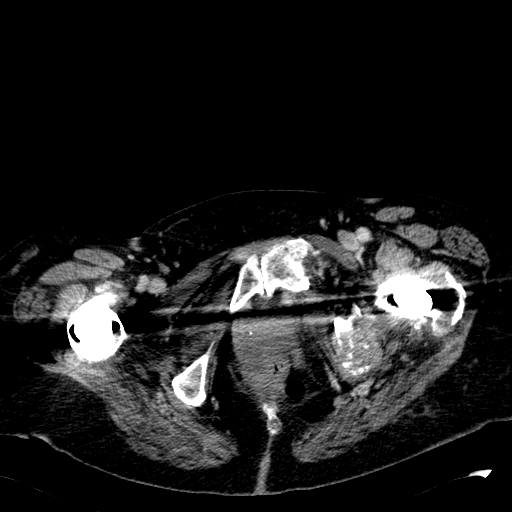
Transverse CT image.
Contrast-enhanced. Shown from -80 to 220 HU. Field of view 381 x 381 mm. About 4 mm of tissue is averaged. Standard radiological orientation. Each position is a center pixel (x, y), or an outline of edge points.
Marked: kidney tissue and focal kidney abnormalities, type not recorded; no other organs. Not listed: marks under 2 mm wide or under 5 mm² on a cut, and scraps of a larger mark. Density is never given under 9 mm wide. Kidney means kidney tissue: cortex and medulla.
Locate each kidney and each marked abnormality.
No kidney is on this slice, which lies roughly 17 cm below the level of the kidneys.